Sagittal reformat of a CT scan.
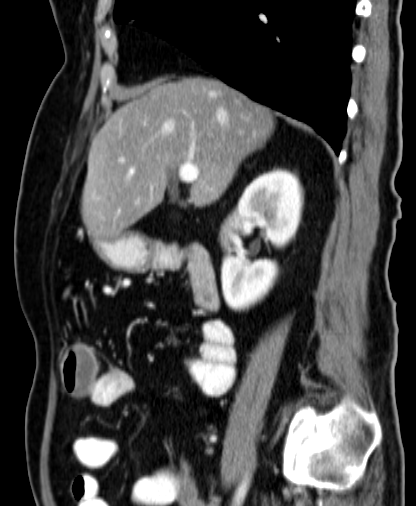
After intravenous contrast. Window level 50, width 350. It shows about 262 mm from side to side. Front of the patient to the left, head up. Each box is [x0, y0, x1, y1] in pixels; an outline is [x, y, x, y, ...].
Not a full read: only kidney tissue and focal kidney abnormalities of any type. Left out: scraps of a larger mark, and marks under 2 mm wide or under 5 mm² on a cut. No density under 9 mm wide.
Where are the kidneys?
Right kidney tissue: in two parts, outline [229, 254, 239, 255, 241, 257, 241, 261, 246, 264, 251, 264, 258, 259, 271, 260, 274, 262, 276, 267, 273, 279, 265, 294, 255, 303, 241, 309, 231, 307, 224, 299, 222, 292, 221, 271, 224, 259] and outline [277, 170, 288, 171, 293, 174, 297, 179, 297, 184, 301, 195, 301, 205, 300, 215, 298, 218, 298, 226, 294, 234, 282, 247, 276, 247, 268, 238, 266, 232, 263, 229, 261, 229, 256, 223, 246, 218, 241, 218, 236, 221, 231, 227, 229, 242, 224, 243, 222, 240, 223, 226, 238, 209, 239, 203, 247, 186, 261, 176].
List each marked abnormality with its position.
No lesion is recorded in the right kidney on this cut.